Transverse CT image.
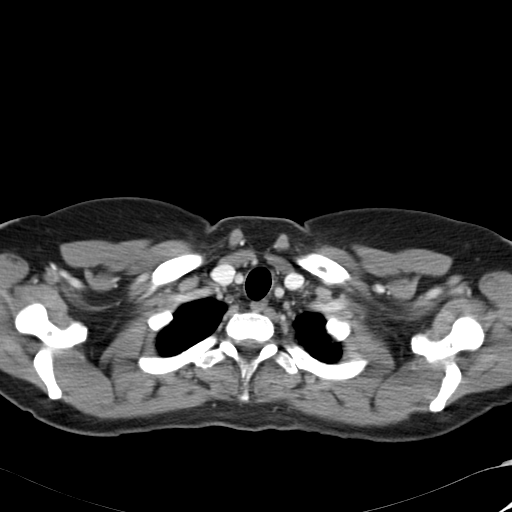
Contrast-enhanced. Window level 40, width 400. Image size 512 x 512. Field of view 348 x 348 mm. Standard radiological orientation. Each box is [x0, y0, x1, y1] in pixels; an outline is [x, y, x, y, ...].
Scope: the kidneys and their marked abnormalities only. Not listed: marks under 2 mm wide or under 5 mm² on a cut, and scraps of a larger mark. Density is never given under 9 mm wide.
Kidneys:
No kidney is on this slice, which lies about 24 cm above the level of the kidneys.